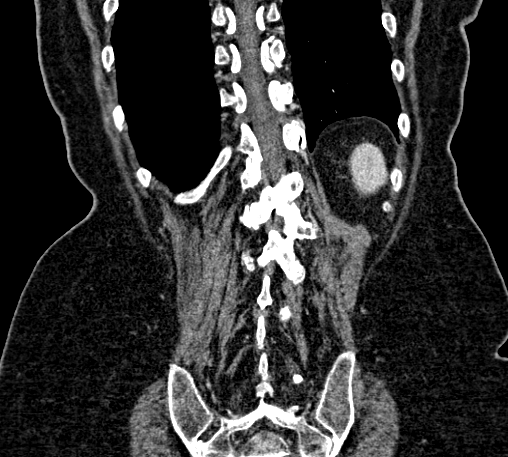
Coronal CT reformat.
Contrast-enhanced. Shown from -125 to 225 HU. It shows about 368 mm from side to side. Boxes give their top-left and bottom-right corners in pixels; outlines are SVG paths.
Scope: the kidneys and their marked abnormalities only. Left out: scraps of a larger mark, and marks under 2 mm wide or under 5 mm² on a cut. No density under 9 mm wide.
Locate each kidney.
The right kidney is not seen on this cut. Left kidney x1=347 y1=141 x2=389 y2=194.
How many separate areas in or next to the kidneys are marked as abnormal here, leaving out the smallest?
None.
The left kidney shows no marked lesion here.